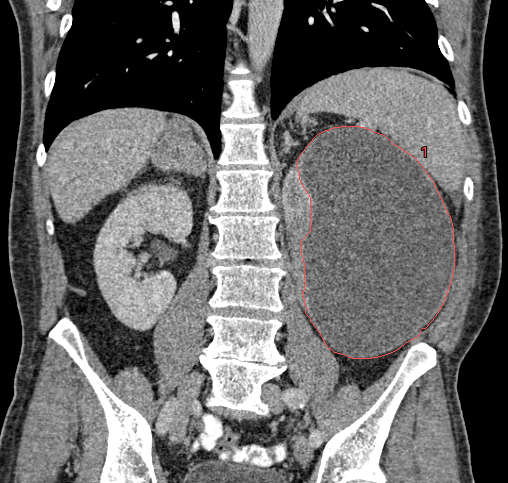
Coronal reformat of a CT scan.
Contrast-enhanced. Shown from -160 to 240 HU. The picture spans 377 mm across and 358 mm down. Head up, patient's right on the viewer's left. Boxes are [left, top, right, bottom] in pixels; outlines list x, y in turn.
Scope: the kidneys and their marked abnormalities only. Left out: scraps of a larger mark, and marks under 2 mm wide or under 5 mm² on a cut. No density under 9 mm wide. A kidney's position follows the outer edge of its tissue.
The right renal parenchyma is at [93, 185, 195, 332]. Left kidney tissue: outline [297, 162, 301, 172, 301, 179, 312, 197, 312, 231, 303, 242, 303, 253, 306, 263, 307, 282, 305, 298, 308, 306, 308, 312, 304, 311, 301, 305, 290, 267, 289, 246, 285, 235, 284, 215, 282, 211, 282, 197, 284, 188, 290, 171].
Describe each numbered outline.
1. The left kidney has a focal abnormality of 171 mm, average density 10 HU, lower than the kidney tissue beside it (about 65 HU).